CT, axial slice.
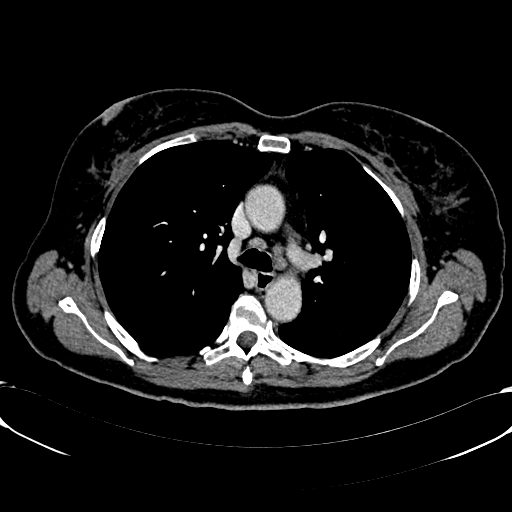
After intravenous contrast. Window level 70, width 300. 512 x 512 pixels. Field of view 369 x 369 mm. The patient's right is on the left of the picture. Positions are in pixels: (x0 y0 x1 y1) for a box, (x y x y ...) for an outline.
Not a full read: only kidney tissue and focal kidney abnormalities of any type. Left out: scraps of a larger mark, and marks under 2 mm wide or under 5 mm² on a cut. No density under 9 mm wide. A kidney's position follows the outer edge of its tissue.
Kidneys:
The slice lies above the level of the kidneys, by roughly 16 cm; no kidney tissue is cut.